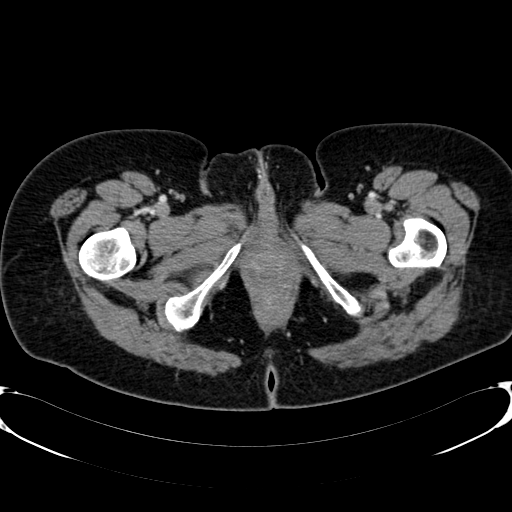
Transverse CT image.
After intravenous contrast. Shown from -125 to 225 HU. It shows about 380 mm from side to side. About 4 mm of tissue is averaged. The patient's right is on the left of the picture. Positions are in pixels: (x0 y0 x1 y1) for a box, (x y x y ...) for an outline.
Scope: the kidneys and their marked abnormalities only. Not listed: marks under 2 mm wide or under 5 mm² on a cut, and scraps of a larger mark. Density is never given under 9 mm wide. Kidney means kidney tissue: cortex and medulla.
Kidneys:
The slice lies below the level of the kidney, by about 20 cm; no kidney tissue is cut.